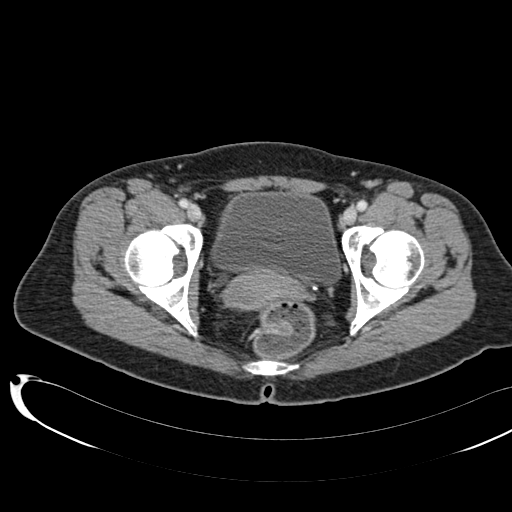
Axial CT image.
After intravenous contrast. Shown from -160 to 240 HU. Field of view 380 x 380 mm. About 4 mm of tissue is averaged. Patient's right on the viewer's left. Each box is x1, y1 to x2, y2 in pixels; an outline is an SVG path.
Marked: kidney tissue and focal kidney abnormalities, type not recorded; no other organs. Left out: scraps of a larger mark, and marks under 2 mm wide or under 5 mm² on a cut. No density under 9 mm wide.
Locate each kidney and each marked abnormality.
No kidney is on this slice, which lies about 16 cm below the level of the kidneys.